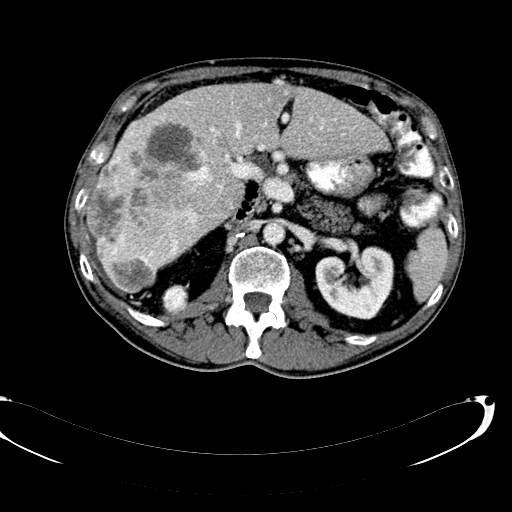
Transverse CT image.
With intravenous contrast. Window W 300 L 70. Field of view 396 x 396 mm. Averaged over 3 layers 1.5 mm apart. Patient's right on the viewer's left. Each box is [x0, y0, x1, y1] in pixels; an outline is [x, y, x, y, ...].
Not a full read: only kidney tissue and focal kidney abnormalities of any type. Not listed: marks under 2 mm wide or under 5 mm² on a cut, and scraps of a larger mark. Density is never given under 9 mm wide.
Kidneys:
The right renal fossa holds no kidney. Left kidney tissue: outline [368, 247, 378, 247, 381, 250, 388, 252, 392, 257, 392, 290, 390, 291, 387, 300, 384, 302, 383, 306, 381, 307, 378, 314, 375, 317, 370, 319, 350, 317, 349, 315, 337, 312, 327, 303, 321, 291, 319, 290, 317, 278, 315, 277, 315, 268, 317, 267, 318, 262, 325, 259, 326, 257, 336, 257, 337, 259, 343, 261, 345, 266, 344, 273, 340, 276, 341, 282, 345, 286, 352, 288, 353, 290, 358, 290, 359, 288, 365, 286, 369, 281, 368, 276, 360, 262, 362, 252].
No focal abnormality is marked in the left kidney on this image.